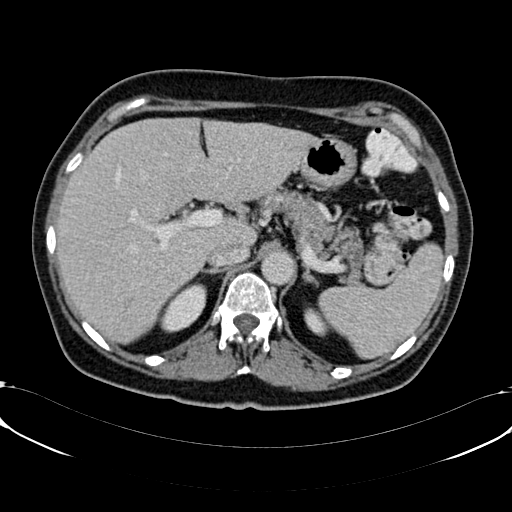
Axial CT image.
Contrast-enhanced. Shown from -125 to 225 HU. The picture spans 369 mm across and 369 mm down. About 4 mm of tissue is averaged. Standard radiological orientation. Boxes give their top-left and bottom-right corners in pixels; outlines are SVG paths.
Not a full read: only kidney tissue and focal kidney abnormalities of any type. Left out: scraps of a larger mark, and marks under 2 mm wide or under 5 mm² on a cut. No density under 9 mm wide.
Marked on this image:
The right renal parenchyma is at x1=160 y1=283 x2=207 y2=334, cut through its upper pole. The left renal parenchyma is at x1=302 y1=307 x2=328 y2=337, cut through its upper pole.
No focal abnormality is marked in either kidney on this image.